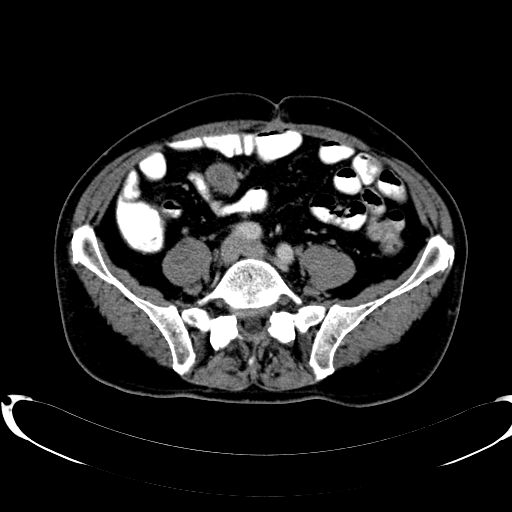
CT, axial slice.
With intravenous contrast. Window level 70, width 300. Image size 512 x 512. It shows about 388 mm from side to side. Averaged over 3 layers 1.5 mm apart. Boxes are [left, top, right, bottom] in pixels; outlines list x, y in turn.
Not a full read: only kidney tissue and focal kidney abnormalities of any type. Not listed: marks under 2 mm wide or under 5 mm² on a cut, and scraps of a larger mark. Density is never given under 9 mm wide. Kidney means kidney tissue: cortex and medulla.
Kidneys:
The slice lies below the level of the kidneys, by about 3 cm; no kidney tissue is cut.